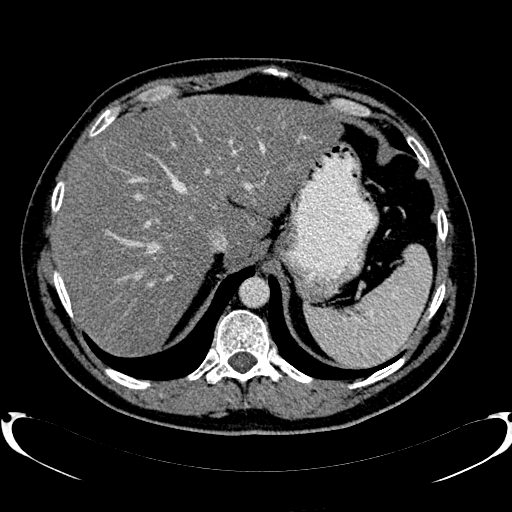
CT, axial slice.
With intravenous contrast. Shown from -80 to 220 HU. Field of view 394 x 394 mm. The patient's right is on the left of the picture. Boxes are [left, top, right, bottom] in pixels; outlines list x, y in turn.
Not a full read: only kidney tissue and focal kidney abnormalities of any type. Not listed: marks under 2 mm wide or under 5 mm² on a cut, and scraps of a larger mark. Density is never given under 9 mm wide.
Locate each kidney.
This slice is about 3 cm above the level of the kidneys and shows no kidney.
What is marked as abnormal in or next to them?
None.